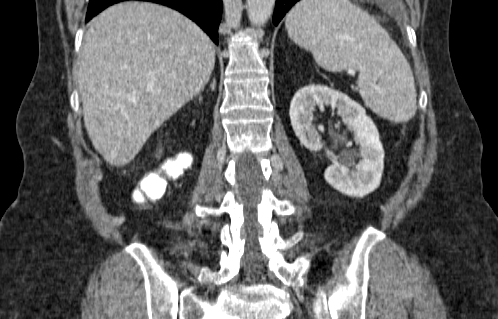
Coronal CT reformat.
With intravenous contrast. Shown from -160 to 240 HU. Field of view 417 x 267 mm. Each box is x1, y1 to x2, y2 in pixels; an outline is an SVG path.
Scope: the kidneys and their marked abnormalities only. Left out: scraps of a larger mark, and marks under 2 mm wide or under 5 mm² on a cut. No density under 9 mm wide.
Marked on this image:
There is no right kidney. Left kidney tissue: outline M312 83L322 84L324 86H332L335 89L343 93H346L353 100L361 104L371 120L374 122L379 133L384 154L383 170L380 183L379 186L372 192L368 193L363 197H350L340 192L331 186L327 182L325 177V170L330 164V160L327 157L329 154L336 156L347 168L350 169L354 168L358 161L360 160V146L356 143L354 136L346 127L338 112L335 109H333L330 104H328L323 109L317 107L314 110V124L315 127L318 129L324 143V147L321 150H317L315 152L308 150L306 147L302 145L296 136L290 120V104L297 90L302 86H306Z.
| Finding and side | Description | Size on this cut | Attenuation | Position |
|---|---|---|---|---|
| area marked in the renal sinus, left kidney | as with every area marked in the sinus, lesion and collecting system are not told apart; marked on only a few slices | - | - | point (327, 122) |
| area marked in the renal sinus, left kidney | seen only at its margin on this cut | - | - | x1=326 y1=130 x2=348 y2=144 |
| area marked in the renal sinus, left kidney | - | - | average density 10 HU, close to water in density, hypodense to the adjacent parenchyma (85 HU) | x1=338 y1=148 x2=355 y2=162 |